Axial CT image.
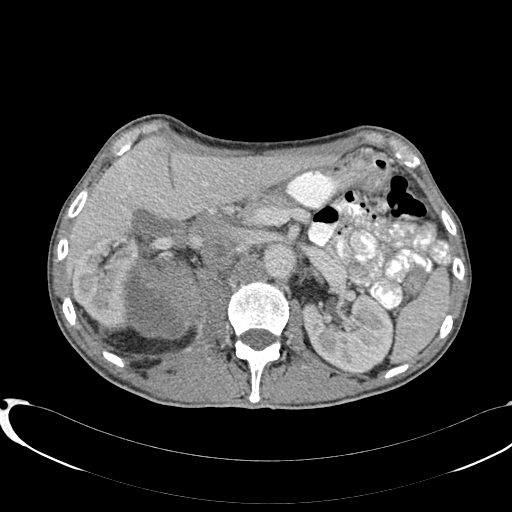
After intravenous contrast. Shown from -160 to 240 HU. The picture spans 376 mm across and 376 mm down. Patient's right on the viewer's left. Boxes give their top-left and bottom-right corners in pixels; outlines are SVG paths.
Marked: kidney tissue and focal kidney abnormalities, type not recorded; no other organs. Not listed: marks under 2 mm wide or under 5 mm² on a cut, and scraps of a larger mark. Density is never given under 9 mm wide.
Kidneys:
Right kidney tissue: x1=70 y1=227 x2=141 y2=330. Left kidney x1=302 y1=294 x2=394 y2=375.
No focal abnormality is marked in either kidney on this image.